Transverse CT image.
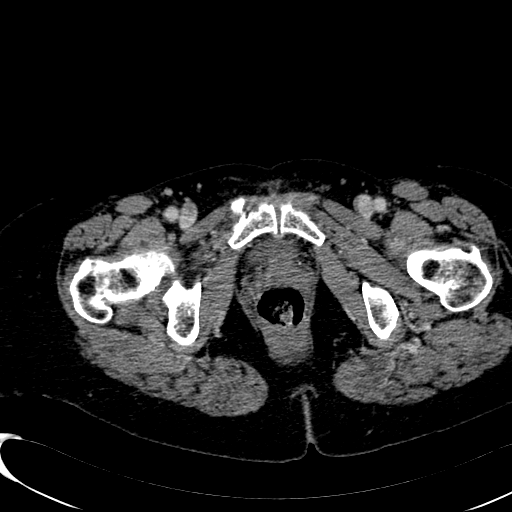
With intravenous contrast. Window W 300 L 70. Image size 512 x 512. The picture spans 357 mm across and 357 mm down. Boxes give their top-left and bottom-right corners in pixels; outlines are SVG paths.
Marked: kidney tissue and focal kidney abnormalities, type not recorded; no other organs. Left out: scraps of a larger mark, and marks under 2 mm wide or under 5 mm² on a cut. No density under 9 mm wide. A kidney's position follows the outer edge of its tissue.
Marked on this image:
The slice lies below the level of the kidneys, by about 19 cm; no kidney tissue is cut.